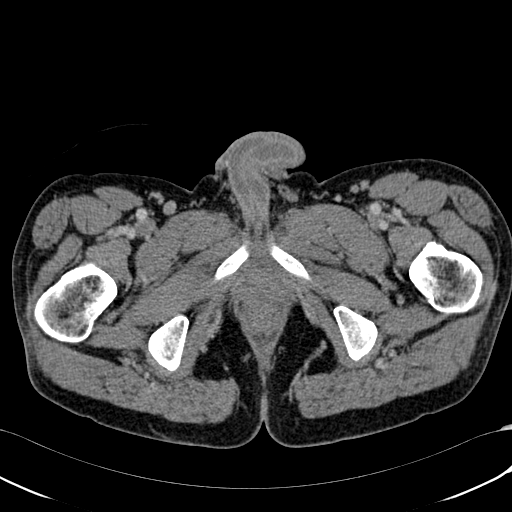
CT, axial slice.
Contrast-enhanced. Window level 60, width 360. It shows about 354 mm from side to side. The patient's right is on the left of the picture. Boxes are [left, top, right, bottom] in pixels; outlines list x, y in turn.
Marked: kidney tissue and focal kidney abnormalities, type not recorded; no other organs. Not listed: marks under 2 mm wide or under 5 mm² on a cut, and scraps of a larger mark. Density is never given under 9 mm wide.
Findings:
No kidney is on this slice, which lies roughly 21 cm below the level of the kidneys.